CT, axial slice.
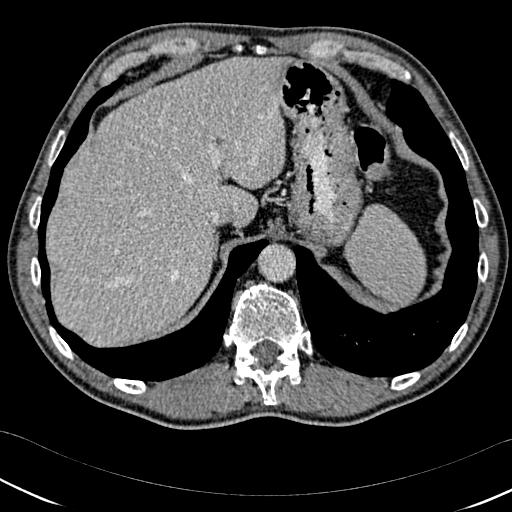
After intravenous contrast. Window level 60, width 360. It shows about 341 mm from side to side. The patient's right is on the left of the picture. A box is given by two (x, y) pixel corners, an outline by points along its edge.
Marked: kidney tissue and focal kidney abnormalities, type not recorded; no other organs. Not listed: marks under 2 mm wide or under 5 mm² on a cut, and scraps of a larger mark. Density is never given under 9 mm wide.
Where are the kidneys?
No kidney is on this slice, which lies less than 3 cm above the level of the kidneys.
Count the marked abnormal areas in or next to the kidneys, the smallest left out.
None.